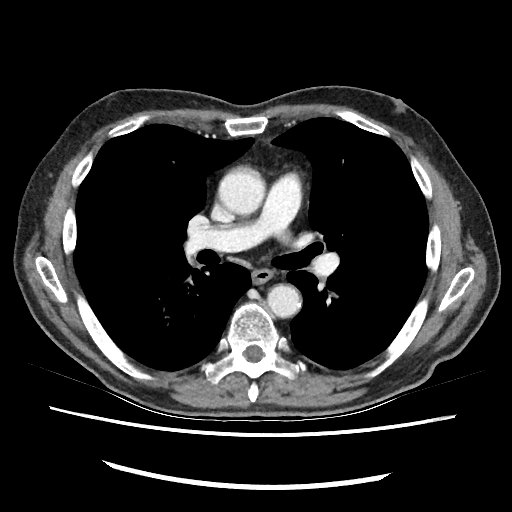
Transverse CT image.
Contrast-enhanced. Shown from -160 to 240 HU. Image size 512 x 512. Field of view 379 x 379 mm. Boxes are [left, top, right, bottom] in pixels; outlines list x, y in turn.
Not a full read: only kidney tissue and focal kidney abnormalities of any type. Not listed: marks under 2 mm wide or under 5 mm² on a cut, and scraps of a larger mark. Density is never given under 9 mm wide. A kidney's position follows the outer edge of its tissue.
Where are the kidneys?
No kidney is on this slice, which lies roughly 15 cm above the level of the kidneys.
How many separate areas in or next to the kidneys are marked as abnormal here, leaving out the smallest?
None.